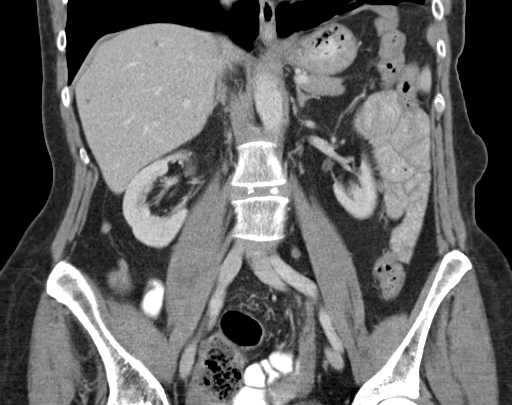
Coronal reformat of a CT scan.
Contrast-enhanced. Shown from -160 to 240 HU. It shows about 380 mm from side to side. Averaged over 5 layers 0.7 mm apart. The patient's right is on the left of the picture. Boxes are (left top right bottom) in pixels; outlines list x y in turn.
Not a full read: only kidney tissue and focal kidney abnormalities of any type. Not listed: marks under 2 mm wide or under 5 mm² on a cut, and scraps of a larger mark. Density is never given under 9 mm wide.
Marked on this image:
Right kidney tissue: (121 151 190 250). The left renal parenchyma is at (333 158 379 221).
No lesion is recorded in either kidney on this cut.